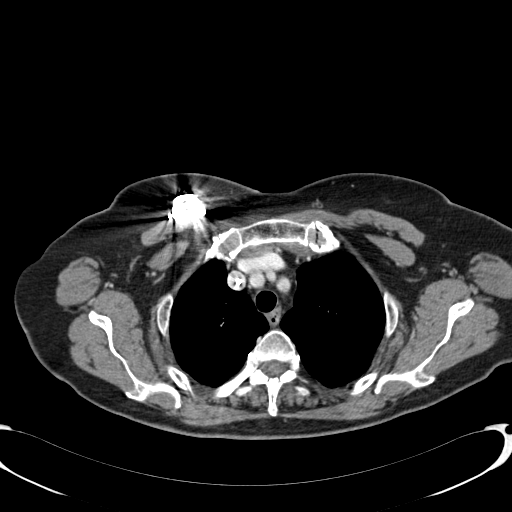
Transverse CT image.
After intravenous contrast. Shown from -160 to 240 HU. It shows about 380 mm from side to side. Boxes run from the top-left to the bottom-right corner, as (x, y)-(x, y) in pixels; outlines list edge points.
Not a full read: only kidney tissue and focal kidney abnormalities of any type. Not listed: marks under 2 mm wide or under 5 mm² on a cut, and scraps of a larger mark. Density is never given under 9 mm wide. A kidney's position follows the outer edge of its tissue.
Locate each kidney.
The slice lies above the level of the kidneys, by roughly 21 cm; no kidney tissue is cut.
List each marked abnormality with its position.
None.